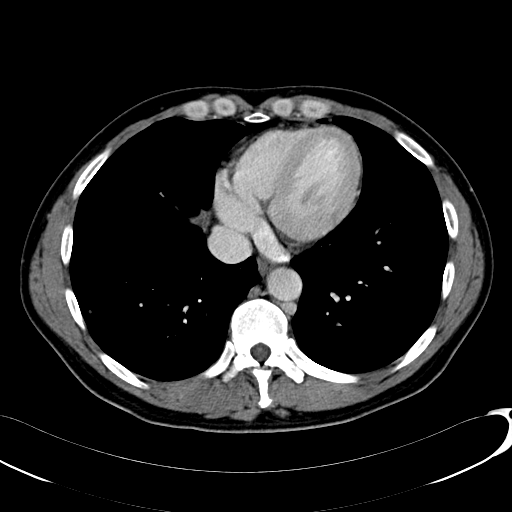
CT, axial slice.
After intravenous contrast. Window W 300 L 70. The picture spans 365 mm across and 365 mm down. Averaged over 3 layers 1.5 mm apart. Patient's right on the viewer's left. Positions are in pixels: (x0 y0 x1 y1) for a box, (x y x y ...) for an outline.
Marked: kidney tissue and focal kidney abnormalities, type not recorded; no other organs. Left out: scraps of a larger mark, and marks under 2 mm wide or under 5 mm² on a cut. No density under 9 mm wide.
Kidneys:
The slice lies above the level of the kidneys, by about 8 cm; no kidney tissue is cut.